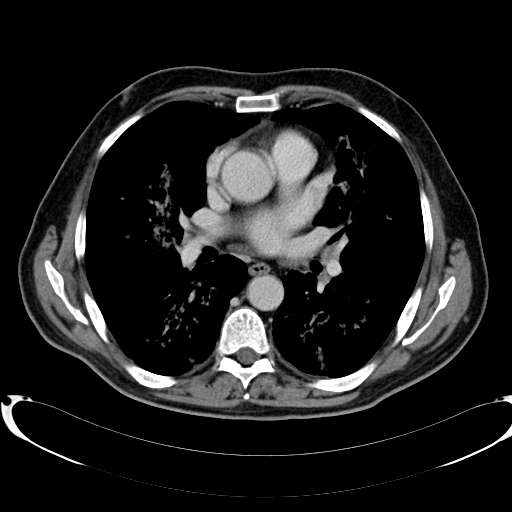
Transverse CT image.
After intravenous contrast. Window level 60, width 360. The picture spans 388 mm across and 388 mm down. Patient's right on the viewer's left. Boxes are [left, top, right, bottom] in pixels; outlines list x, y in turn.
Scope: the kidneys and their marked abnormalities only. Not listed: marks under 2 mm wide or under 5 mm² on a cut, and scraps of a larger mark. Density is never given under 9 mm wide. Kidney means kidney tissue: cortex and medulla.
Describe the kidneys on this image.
The slice lies above the level of the kidneys, by roughly 16 cm; no kidney tissue is cut.